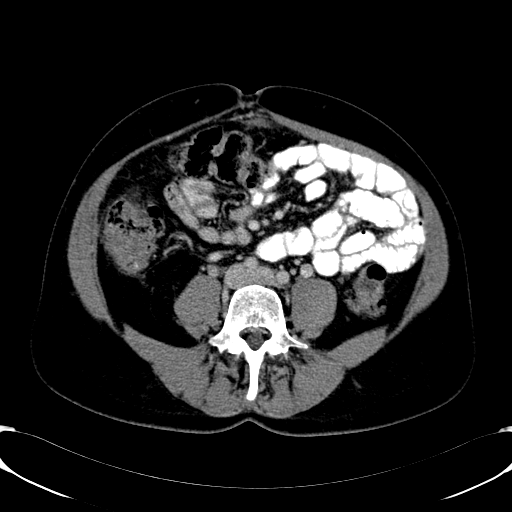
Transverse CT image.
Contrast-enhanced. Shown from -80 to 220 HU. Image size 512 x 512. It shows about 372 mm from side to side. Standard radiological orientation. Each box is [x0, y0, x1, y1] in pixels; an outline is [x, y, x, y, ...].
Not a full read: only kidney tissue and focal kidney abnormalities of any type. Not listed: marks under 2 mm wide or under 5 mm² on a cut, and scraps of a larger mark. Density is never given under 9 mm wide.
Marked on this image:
No kidney is on this slice, which lies less than 3 cm below the level of the kidneys.